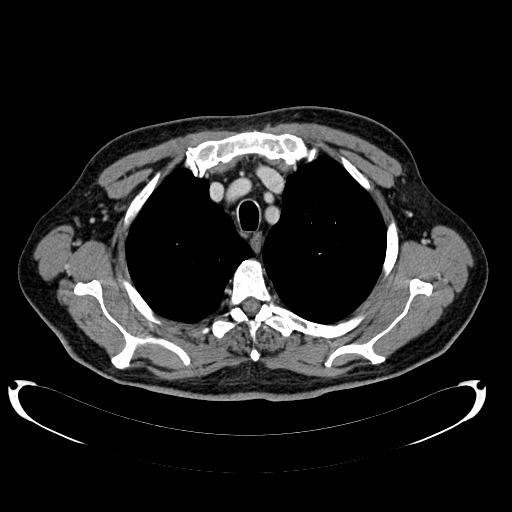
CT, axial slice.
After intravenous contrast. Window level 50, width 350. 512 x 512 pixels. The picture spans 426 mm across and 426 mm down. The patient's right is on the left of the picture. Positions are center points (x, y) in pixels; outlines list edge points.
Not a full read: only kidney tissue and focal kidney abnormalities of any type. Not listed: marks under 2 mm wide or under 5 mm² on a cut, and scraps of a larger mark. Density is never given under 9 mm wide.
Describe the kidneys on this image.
This slice is about 23 cm above the level of the kidneys and shows no kidney.